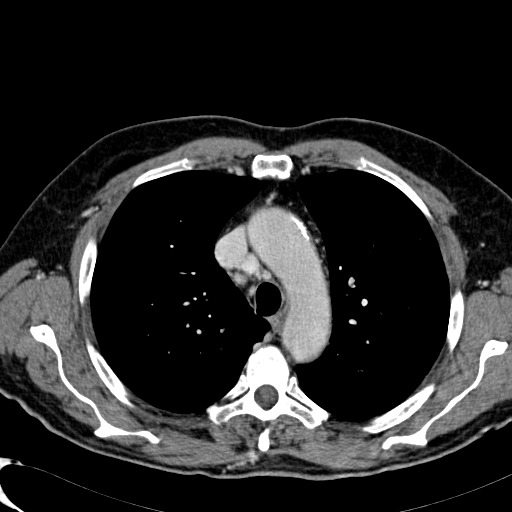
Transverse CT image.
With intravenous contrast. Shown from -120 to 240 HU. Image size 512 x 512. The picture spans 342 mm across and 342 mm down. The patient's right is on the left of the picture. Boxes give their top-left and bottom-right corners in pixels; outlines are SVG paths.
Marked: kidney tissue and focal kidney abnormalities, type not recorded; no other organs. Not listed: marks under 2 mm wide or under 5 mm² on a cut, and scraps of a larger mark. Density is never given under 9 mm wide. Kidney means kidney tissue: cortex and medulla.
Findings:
This slice is roughly 20 cm above the level of the kidneys and shows no kidney.